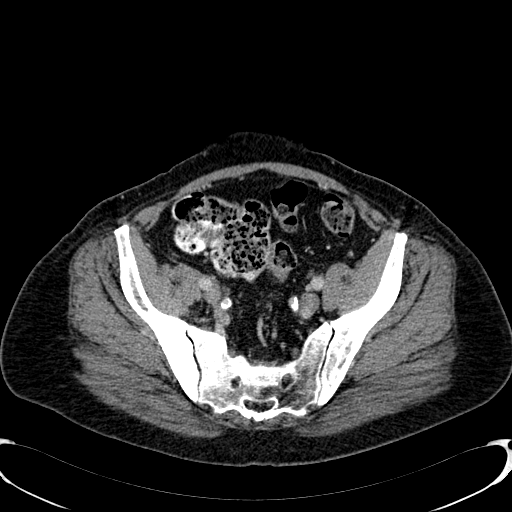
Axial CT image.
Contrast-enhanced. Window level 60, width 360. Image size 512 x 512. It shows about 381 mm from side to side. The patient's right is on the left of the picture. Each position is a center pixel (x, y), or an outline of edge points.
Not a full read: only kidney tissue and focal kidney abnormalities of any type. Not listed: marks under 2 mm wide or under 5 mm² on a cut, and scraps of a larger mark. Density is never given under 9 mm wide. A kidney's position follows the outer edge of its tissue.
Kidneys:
No kidney is on this slice, which lies about 11 cm below the level of the kidneys.